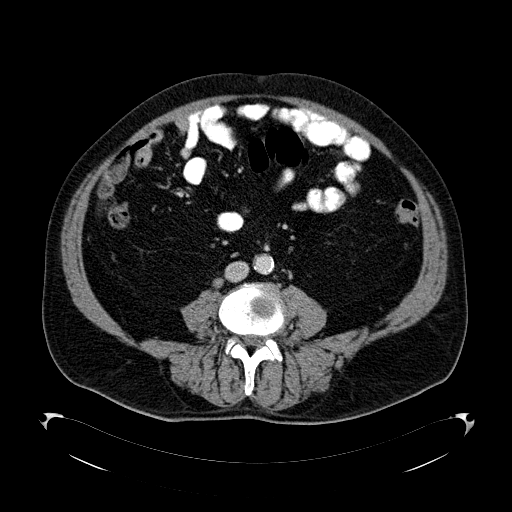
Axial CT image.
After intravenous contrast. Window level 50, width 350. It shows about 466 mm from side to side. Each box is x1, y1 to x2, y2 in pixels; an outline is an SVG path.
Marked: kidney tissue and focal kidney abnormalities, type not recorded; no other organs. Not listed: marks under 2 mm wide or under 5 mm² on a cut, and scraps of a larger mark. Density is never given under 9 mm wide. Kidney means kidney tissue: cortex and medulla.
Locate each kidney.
The slice lies below the level of the kidneys, by roughly 3 cm; no kidney tissue is cut.
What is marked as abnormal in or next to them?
None.